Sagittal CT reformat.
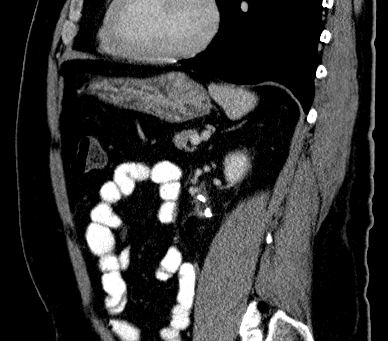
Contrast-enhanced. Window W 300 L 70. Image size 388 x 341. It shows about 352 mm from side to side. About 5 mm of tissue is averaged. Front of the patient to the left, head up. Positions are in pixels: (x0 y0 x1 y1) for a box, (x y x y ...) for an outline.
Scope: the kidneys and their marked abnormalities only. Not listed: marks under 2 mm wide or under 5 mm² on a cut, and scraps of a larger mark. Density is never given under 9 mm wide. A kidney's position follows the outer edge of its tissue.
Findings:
Left kidney tissue: outline (233 151 241 151 242 153 247 154 250 158 250 164 249 165 249 170 247 173 242 176 237 184 229 184 224 171 224 163 227 155 230 152).
No focal abnormality is recorded in the left kidney on this cut.